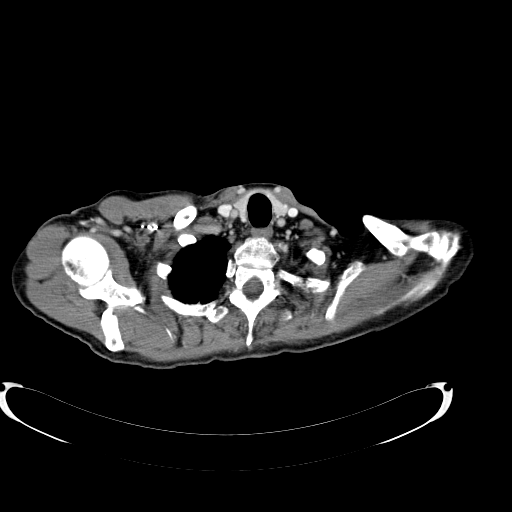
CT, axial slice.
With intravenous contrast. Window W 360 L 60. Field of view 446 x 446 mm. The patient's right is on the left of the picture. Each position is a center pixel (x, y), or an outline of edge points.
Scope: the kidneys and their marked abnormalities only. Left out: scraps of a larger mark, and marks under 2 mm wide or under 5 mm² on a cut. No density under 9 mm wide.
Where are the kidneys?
The slice lies above the level of the kidneys, by roughly 28 cm; no kidney tissue is cut.
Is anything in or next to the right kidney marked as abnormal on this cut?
No.
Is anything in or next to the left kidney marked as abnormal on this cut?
No.